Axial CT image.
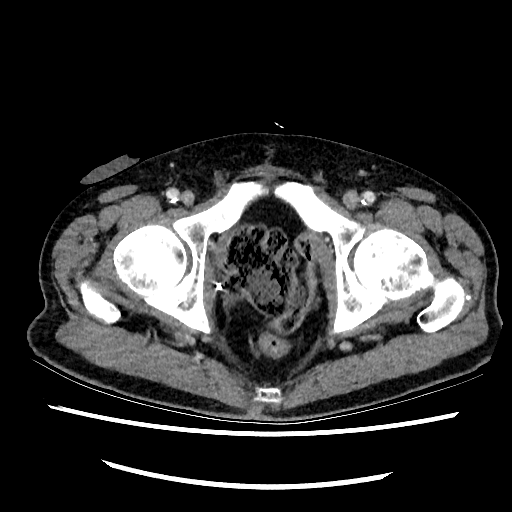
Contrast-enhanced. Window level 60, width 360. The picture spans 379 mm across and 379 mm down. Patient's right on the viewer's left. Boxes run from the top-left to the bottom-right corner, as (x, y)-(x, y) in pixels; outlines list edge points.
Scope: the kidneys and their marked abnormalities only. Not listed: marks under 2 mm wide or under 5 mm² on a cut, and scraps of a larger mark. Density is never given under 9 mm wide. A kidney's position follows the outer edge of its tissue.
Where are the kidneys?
This slice is about 19 cm below the level of the kidneys and shows no kidney.
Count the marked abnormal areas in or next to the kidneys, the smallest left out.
None.